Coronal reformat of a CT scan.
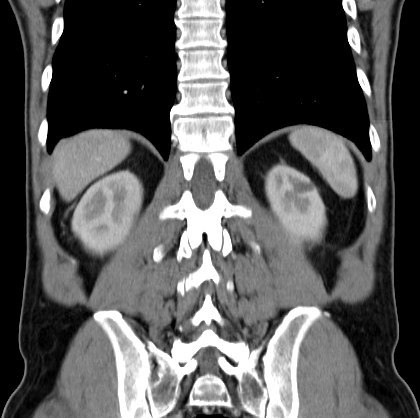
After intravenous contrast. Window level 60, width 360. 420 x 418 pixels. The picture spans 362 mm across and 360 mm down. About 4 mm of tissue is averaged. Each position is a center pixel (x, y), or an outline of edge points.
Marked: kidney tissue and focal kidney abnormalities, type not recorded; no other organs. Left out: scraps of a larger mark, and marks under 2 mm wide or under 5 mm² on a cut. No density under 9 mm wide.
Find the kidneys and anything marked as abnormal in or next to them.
Right kidney tissue: outline (122, 170) (129, 170) (138, 179) (140, 183) (142, 189) (142, 198) (140, 200) (138, 212) (136, 214) (129, 232) (117, 245) (108, 251) (101, 253) (98, 251) (93, 251) (86, 247) (73, 230) (72, 220) (75, 209) (81, 198) (92, 185) (104, 176). Left kidney tissue: outline (282, 162) (305, 174) (310, 179) (310, 182) (314, 185) (314, 187) (318, 190) (325, 206) (326, 220) (322, 236) (319, 240) (306, 240) (302, 244) (296, 242) (283, 229) (270, 207) (266, 190) (267, 176) (269, 171) (276, 164).
Left renal focal lesion, lateral upper pole, at center (313, 183). Left renal focal lesion, at point (315, 187); marked on only a few slices.
No focal lesion is recorded in the right kidney on this cut.